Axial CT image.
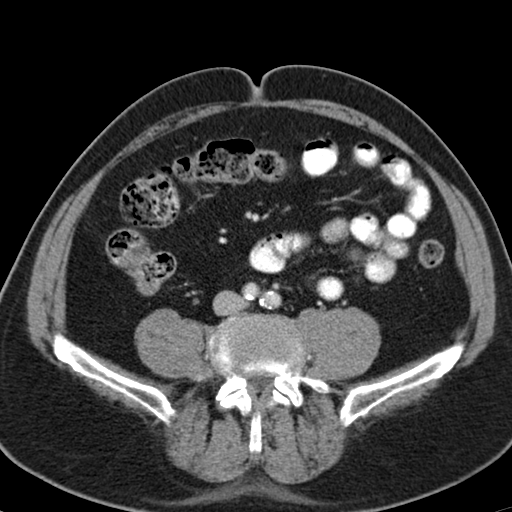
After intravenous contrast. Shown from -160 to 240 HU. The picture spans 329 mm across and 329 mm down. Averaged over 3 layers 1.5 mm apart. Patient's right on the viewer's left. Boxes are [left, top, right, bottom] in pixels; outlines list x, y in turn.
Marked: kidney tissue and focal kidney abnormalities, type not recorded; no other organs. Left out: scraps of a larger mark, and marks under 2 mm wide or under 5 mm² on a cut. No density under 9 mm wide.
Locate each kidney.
The slice lies below the level of the kidneys, by less than 3 cm; no kidney tissue is cut.
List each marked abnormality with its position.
None.